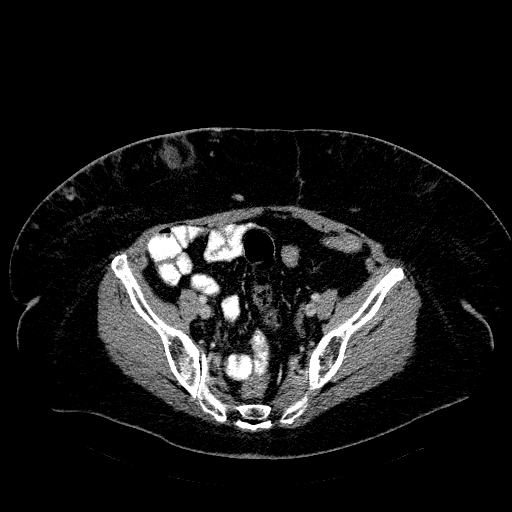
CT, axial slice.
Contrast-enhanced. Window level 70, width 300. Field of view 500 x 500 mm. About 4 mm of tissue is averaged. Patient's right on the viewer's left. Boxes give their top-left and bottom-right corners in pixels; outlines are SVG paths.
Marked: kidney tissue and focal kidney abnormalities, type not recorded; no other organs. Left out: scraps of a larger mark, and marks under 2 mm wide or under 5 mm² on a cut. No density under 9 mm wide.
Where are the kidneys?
This slice is about 13 cm below the level of the kidneys and shows no kidney.
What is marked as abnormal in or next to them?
None.